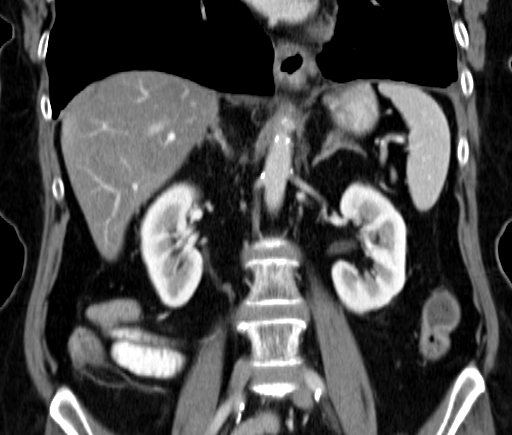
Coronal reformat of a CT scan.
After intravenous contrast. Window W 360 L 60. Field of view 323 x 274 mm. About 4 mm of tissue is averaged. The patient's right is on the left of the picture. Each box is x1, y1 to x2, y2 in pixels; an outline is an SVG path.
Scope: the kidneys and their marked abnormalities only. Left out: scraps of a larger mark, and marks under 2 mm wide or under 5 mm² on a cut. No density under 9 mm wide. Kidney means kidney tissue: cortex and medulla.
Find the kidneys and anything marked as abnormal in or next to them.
The right renal parenchyma is at x1=140 y1=183 x2=205 y2=310. The left renal parenchyma is at x1=331 y1=183 x2=408 y2=315.
No lesion is recorded in either kidney on this cut.